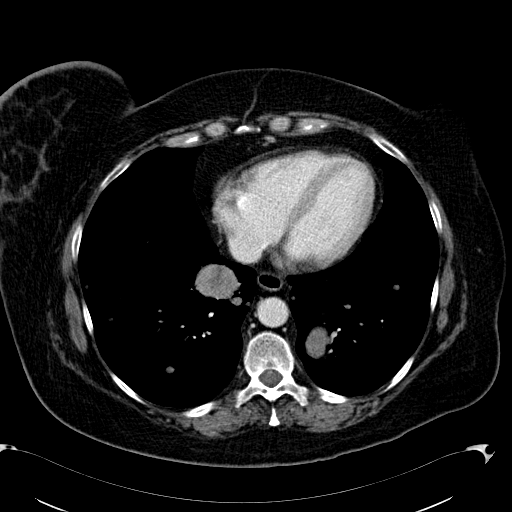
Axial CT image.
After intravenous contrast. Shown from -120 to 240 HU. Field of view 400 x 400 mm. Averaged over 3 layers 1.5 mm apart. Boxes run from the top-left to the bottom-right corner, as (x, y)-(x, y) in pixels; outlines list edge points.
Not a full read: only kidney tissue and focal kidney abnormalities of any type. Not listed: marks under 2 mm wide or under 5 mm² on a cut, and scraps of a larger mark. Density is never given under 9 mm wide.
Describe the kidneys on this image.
The slice lies above the level of the kidneys, by roughly 6 cm; no kidney tissue is cut.